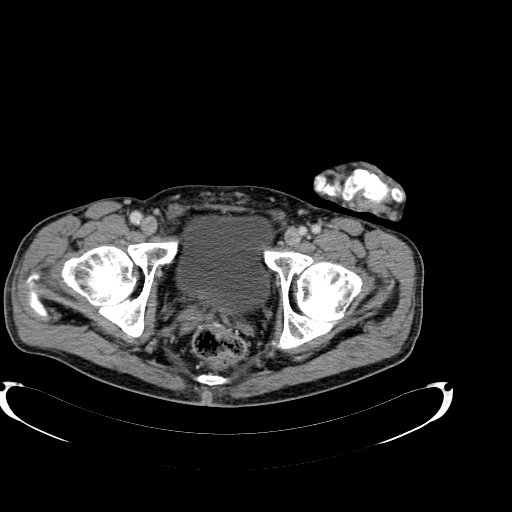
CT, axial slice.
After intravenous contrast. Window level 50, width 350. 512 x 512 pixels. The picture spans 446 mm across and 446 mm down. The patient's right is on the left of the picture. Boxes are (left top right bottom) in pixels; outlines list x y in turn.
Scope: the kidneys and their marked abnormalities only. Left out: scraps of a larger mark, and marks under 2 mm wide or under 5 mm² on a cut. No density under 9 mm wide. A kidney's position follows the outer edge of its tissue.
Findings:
The slice lies below the level of the kidneys, by about 16 cm; no kidney tissue is cut.